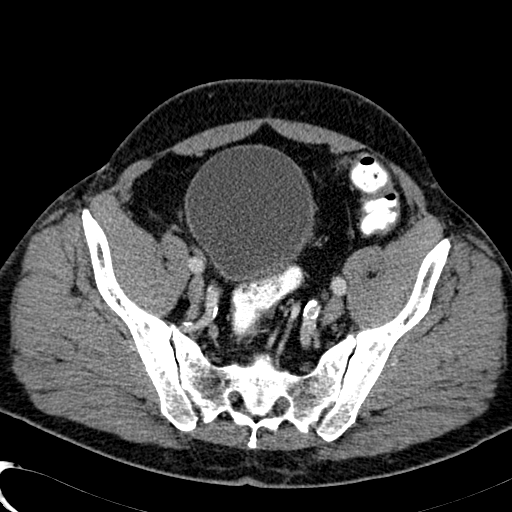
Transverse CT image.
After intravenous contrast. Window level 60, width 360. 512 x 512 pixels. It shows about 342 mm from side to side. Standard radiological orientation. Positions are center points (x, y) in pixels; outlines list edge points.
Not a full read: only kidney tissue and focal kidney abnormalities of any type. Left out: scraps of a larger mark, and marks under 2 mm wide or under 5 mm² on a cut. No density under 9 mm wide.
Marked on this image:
No kidney is on this slice, which lies about 8 cm below the level of the kidneys.